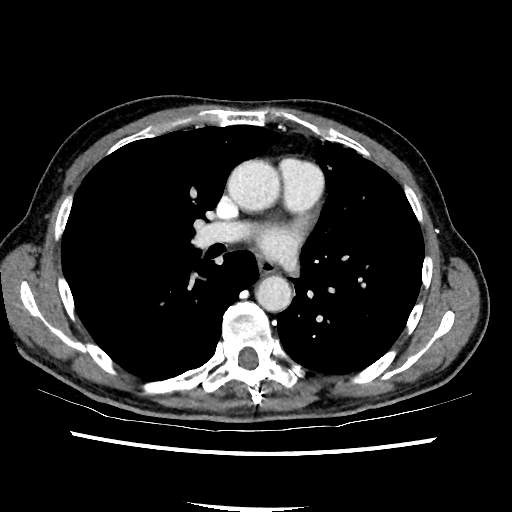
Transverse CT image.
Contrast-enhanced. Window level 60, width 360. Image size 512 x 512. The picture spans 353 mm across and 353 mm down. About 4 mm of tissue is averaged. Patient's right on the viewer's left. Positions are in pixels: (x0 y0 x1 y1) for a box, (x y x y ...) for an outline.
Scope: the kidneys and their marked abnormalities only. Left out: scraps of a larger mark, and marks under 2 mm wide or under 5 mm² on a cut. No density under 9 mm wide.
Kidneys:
This slice is about 12 cm above the level of the kidneys and shows no kidney.